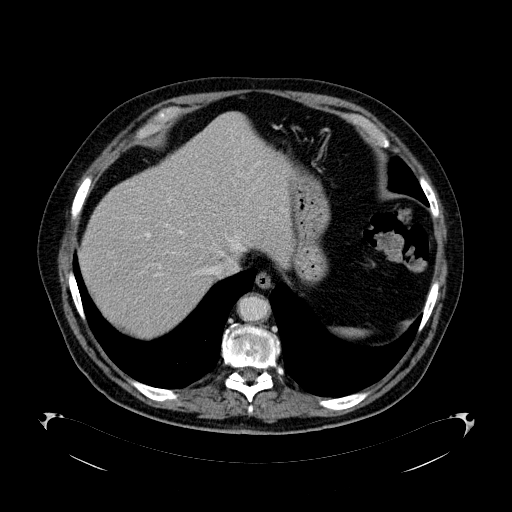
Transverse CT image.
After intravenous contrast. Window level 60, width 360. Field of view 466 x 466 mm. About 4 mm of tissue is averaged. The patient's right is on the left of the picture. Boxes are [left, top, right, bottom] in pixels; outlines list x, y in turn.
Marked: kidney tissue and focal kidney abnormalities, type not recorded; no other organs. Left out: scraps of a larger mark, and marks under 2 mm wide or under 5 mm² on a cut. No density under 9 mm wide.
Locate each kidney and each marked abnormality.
The slice lies above the level of the kidneys, by roughly 8 cm; no kidney tissue is cut.